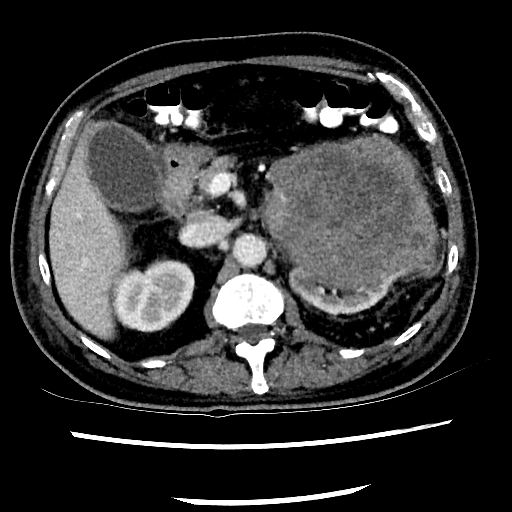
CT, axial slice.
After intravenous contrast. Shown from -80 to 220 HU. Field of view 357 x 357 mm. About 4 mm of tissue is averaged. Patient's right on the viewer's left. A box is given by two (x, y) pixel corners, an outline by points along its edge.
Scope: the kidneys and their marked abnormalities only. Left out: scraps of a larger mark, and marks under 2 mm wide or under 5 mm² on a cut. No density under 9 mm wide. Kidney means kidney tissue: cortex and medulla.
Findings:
Right kidney tissue: outline (166, 261) (181, 262) (182, 264) (185, 264) (194, 275) (195, 288) (194, 293) (192, 294) (191, 303) (188, 305) (188, 307) (185, 309) (184, 313) (181, 316) (173, 321) (168, 327) (162, 328) (161, 330) (145, 332) (138, 331) (137, 328) (126, 327) (119, 320) (115, 308) (115, 293) (119, 281) (122, 279) (123, 275) (127, 274) (128, 272) (139, 271) (142, 274) (143, 272) (147, 271) (152, 265), cut through its upper pole. Left kidney tissue: outline (296, 269) (304, 277) (320, 283) (326, 283) (350, 291) (369, 290) (379, 285) (388, 283) (392, 283) (392, 287) (390, 288) (389, 293) (383, 300) (379, 301) (379, 303) (374, 305) (373, 307) (369, 307) (369, 309) (364, 309) (364, 311) (353, 314) (339, 314) (337, 316) (330, 316) (325, 311) (320, 310) (319, 308) (300, 299) (295, 295) (291, 288) (290, 281) (290, 274).
The left kidney has a focal lesion of 135 x 113 mm, outline (363, 136) (378, 136) (390, 140) (400, 147) (409, 156) (431, 208) (437, 231) (438, 257) (433, 270) (428, 274) (423, 274) (421, 272) (419, 274) (411, 274) (396, 279) (391, 283) (380, 285) (374, 289) (365, 291) (349, 291) (325, 283) (319, 283) (301, 276) (297, 270) (293, 257) (270, 234) (265, 227) (261, 218) (261, 206) (267, 193) (274, 186) (268, 178) (268, 169) (274, 162) (292, 155) (296, 155) (308, 147) (328, 143) (346, 143) (357, 138) (361, 138); average density 50 HU, similar to the adjacent parenchyma (65 HU).
The right kidney shows no marked focal lesion here.